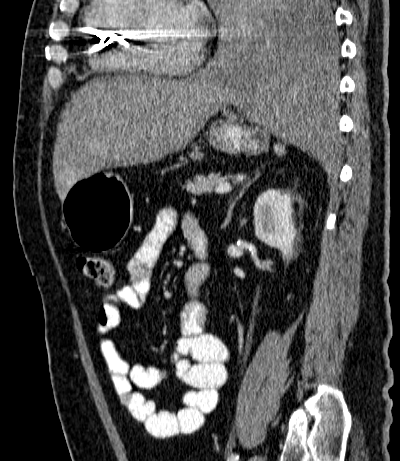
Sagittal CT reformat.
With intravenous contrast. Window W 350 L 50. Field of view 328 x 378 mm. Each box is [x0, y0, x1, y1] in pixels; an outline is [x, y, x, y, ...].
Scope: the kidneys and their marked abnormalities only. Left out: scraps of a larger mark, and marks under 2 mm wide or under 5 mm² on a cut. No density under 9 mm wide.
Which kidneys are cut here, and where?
The left renal parenchyma is at [252, 186, 298, 263].
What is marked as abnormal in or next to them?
Focal abnormality of the left kidney, upper pole, 5 by 5 mm, at [278, 189, 287, 197].